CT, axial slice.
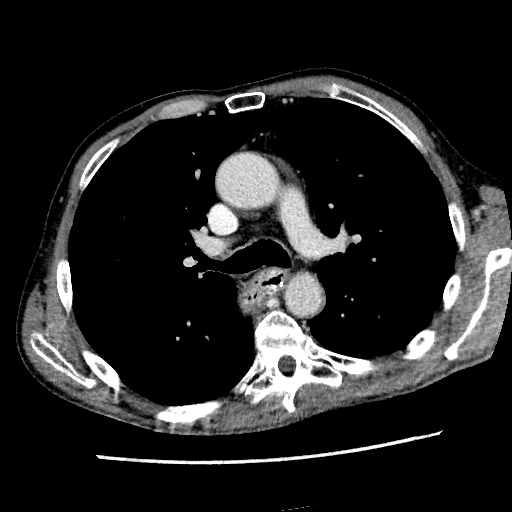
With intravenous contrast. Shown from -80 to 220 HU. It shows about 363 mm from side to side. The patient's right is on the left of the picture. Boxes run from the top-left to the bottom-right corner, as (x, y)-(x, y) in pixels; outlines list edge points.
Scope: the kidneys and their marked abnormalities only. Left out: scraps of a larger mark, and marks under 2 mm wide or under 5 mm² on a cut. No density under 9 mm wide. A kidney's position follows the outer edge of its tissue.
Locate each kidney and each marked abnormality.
No kidney is on this slice, which lies about 12 cm above the level of the kidneys.